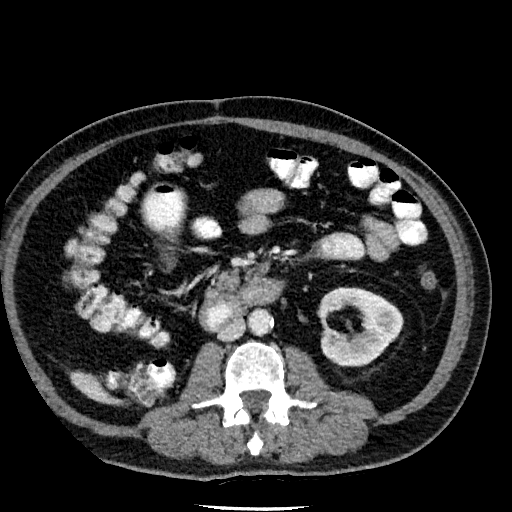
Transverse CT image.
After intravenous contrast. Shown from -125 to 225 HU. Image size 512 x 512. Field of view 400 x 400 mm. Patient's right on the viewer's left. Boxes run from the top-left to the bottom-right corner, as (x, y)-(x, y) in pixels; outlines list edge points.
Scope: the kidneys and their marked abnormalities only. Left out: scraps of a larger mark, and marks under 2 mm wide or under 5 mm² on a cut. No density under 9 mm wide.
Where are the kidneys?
The right renal fossa holds no kidney. Left kidney tissue: (319, 287)-(404, 367).
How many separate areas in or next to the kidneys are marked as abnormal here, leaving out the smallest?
None.
No focal abnormality is marked in the left kidney on this image.